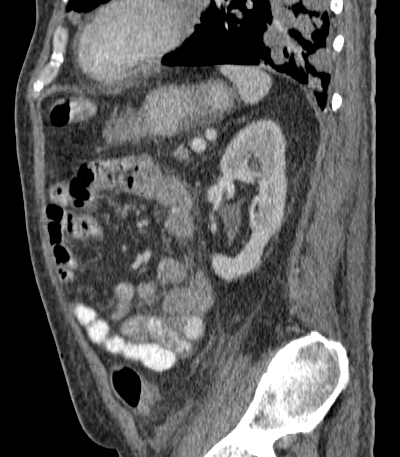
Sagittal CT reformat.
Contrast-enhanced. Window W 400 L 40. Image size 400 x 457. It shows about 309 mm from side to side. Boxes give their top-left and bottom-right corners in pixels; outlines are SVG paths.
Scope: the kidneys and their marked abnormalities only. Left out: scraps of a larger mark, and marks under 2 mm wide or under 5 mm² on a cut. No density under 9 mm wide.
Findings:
The left renal parenchyma is at x1=211 y1=117 x2=289 y2=282.
The left kidney shows no marked focal lesion here.